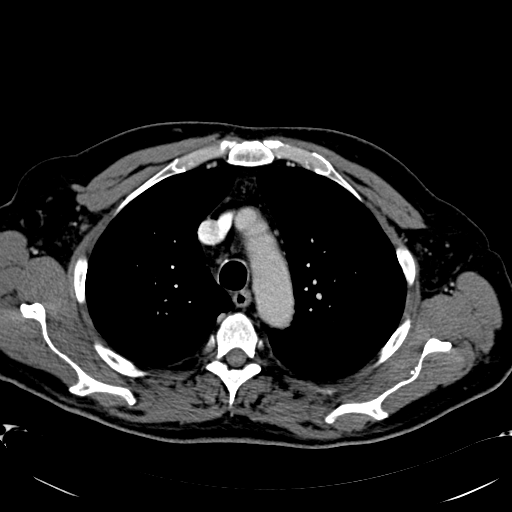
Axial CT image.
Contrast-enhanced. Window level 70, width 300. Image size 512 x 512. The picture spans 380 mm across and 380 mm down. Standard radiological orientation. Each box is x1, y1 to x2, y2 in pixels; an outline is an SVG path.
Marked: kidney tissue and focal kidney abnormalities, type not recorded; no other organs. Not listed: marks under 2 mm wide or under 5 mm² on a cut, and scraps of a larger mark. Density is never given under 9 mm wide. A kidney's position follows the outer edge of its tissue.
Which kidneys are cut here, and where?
This slice is about 22 cm above the level of the kidney and shows no kidney.
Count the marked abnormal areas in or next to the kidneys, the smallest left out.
None.